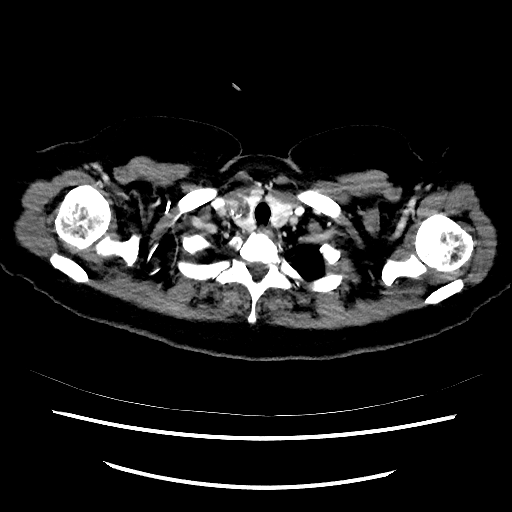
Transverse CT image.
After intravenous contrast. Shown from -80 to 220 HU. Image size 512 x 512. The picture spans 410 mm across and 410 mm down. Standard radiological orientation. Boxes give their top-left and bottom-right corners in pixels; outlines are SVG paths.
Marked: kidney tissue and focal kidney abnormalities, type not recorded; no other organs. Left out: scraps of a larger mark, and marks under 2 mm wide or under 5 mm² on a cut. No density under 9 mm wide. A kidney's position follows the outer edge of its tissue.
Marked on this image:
This slice is roughly 24 cm above the level of the kidneys and shows no kidney.